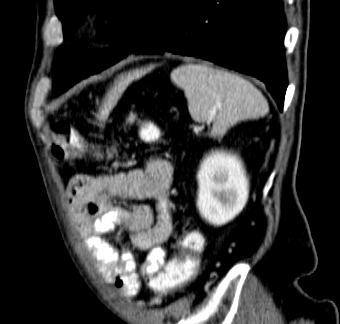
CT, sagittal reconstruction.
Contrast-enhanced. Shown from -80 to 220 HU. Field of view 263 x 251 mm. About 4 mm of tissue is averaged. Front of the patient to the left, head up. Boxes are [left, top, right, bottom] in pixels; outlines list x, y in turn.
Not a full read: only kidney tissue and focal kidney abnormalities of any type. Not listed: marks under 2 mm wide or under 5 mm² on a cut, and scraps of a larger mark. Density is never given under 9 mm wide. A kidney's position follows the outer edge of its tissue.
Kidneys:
The left renal parenchyma is at [195, 147, 252, 229].
No focal abnormality is marked in the left kidney on this image.